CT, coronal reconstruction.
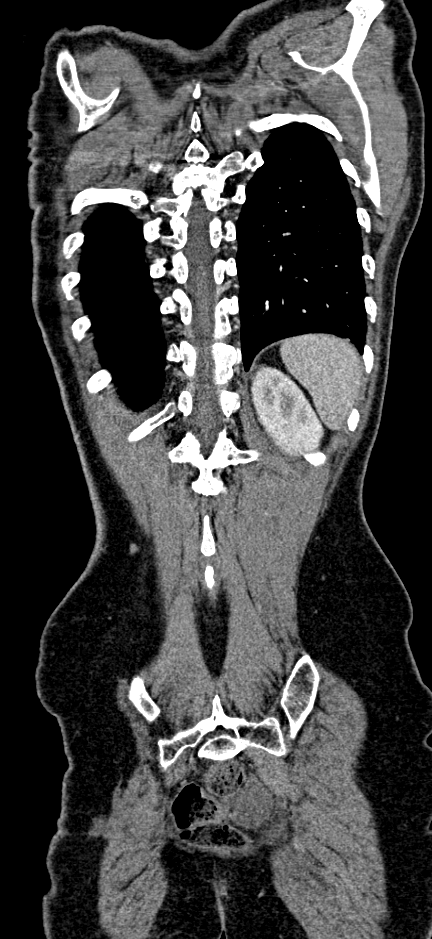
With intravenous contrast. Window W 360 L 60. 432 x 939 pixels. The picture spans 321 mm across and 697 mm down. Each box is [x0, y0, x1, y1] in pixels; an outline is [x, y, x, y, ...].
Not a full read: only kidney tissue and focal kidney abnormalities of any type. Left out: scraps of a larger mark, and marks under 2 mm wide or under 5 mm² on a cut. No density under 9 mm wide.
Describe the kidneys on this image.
No right kidney on this image. Left kidney tissue: outline [262, 365, 276, 368, 286, 374, 303, 392, 312, 408, 316, 412, 323, 424, 324, 430, 324, 436, 316, 450, 299, 456, 290, 456, 277, 445, 268, 435, 265, 429, 261, 426, 253, 407, 252, 381, 254, 374].
The left kidney shows no marked lesion here.